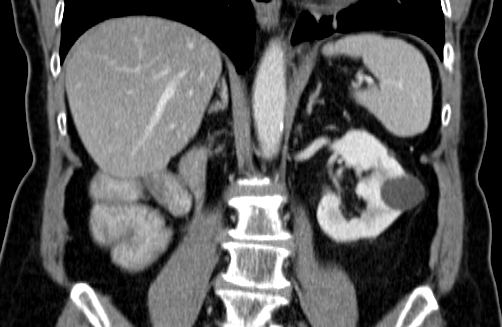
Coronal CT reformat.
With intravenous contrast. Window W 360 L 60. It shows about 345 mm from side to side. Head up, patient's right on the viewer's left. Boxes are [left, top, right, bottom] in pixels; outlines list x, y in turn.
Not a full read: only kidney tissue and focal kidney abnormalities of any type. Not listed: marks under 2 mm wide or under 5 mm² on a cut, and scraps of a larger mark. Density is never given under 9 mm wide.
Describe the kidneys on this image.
There is no right kidney. Left kidney tissue: outline [355, 129, 368, 131, 377, 137, 383, 142, 385, 148, 407, 171, 406, 174, 400, 175, 396, 178, 387, 179, 381, 186, 381, 197, 384, 202, 392, 209, 398, 209, 402, 212, 387, 229, 376, 238, 360, 238, 355, 240, 339, 241, 332, 239, 324, 231, 319, 222, 317, 207, 321, 200, 323, 192, 326, 189, 332, 189, 341, 199, 342, 210, 347, 220, 362, 220, 364, 217, 363, 213, 366, 208, 357, 189, 360, 181, 368, 175, 351, 165, 344, 160, 340, 155, 332, 150, 333, 144, 337, 140, 340, 139, 348, 131].
30 by 25 mm focal abnormality of the left kidney, lateral part, at [380, 172, 426, 213]; average density 10 HU, close to water in density.